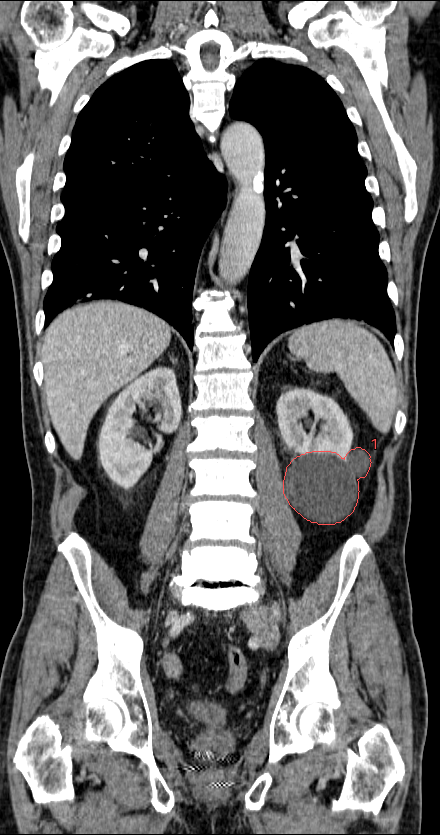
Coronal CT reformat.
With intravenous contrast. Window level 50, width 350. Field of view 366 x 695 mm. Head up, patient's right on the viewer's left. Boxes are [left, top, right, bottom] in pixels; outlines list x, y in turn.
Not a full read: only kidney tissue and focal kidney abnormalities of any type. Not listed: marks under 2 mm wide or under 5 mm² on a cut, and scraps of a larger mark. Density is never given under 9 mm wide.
Right kidney tissue: [97, 364, 183, 491]. Left kidney tissue: outline [299, 388, 311, 389, 328, 397, 331, 397, 339, 404, 343, 412, 347, 416, 351, 427, 352, 444, 350, 449, 351, 452, 346, 458, 346, 461, 340, 460, 338, 456, 332, 455, 330, 453, 313, 453, 311, 455, 300, 456, 299, 453, 295, 453, 292, 449, 290, 449, 286, 441, 284, 440, 281, 433, 280, 425, 278, 423, 277, 404, 279, 398, 284, 393, 292, 389].
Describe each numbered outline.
1. 7.6 x 6.3 cm focal lesion of the left kidney, mean about 5 HU, close to water in density, hypodense to the adjacent parenchyma (130 HU).